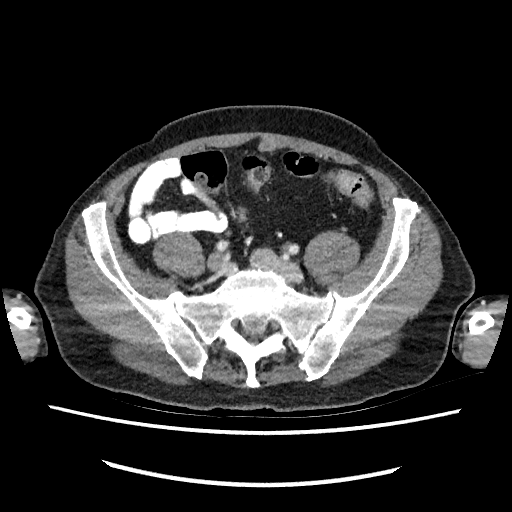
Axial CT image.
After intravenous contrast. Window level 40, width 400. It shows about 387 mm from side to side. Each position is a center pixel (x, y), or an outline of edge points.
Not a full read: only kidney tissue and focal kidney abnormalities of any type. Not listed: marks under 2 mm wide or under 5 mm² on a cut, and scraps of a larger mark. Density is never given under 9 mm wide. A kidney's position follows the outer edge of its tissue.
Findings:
The slice lies below the level of the kidney, by roughly 9 cm; no kidney tissue is cut.